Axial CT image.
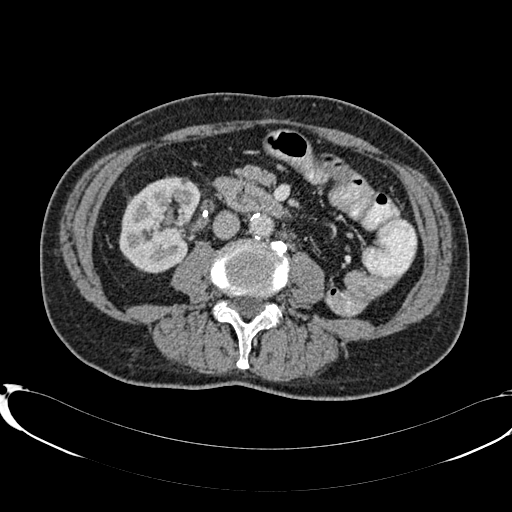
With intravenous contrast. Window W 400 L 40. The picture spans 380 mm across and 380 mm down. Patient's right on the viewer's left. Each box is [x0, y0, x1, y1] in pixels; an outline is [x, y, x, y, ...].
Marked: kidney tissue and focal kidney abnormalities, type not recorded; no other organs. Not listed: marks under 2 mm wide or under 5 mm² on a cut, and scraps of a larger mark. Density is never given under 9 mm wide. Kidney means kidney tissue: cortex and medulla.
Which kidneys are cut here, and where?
Right kidney tissue: outline [174, 177, 181, 178, 181, 183, 183, 185, 184, 185, 188, 181, 193, 183, 200, 192, 200, 201, 194, 213, 191, 216, 186, 215, 183, 217, 183, 211, 179, 203, 176, 201, 173, 201, 168, 206, 166, 212, 163, 215, 162, 220, 160, 220, 159, 228, 162, 229, 160, 231, 161, 231, 172, 230, 163, 229, 177, 229, 181, 234, 183, 240, 187, 244, 186, 255, 179, 263, 173, 265, 168, 269, 165, 269, 164, 271, 157, 272, 156, 274, 154, 272, 141, 271, 121, 251, 120, 236, 121, 230, 123, 229, 123, 218, 125, 210, 127, 209, 128, 203, 132, 200, 132, 198, 134, 198, 137, 194, 145, 189, 147, 186, 149, 186, 151, 183, 157, 182, 162, 179]. The left renal fossa holds no kidney.
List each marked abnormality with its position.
Abnormality of the right kidney, anteromedial part, 0.7 x 0.6 cm, at [180, 176, 190, 186].